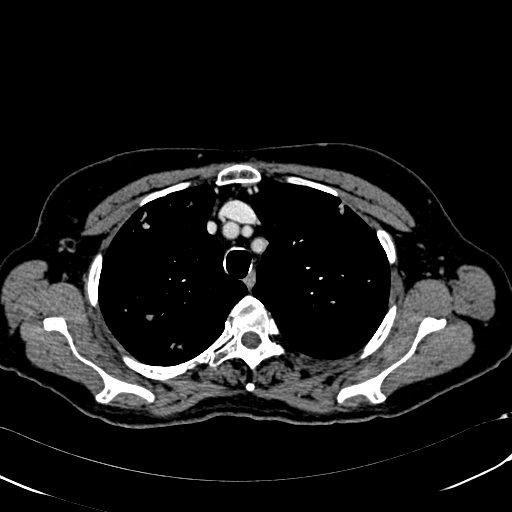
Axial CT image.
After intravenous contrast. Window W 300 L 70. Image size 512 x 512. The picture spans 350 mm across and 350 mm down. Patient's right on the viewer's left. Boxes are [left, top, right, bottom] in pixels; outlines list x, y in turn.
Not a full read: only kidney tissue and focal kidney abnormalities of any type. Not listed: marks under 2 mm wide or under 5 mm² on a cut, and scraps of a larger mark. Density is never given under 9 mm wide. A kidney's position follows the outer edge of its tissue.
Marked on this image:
The slice lies above the level of the kidneys, by roughly 21 cm; no kidney tissue is cut.